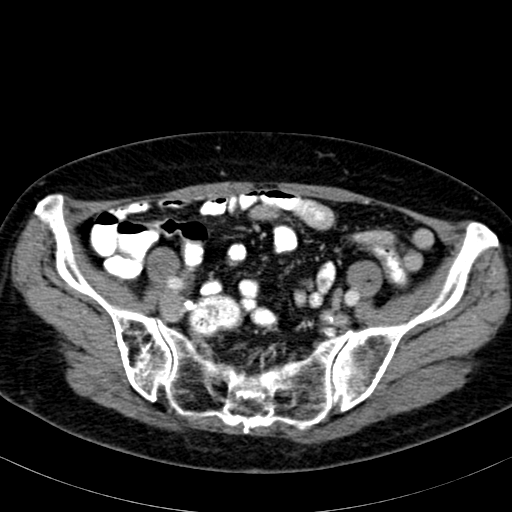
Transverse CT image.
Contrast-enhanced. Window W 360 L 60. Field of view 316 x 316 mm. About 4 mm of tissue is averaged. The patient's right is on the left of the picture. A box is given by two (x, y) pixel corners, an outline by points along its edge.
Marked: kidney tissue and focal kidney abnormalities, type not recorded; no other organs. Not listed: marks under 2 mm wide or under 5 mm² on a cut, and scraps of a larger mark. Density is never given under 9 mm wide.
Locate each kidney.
The slice lies below the level of the kidneys, by roughly 10 cm; no kidney tissue is cut.
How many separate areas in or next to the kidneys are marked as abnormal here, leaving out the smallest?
None.